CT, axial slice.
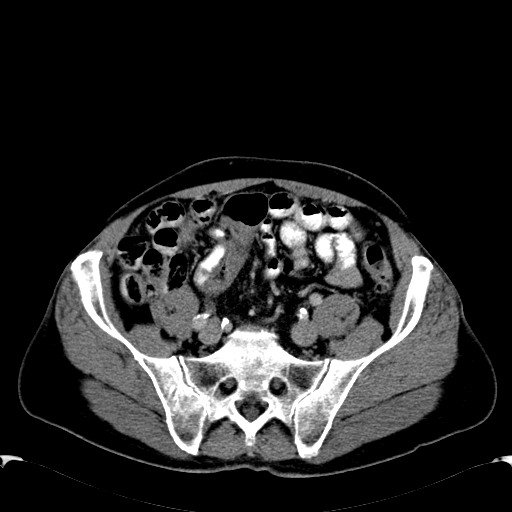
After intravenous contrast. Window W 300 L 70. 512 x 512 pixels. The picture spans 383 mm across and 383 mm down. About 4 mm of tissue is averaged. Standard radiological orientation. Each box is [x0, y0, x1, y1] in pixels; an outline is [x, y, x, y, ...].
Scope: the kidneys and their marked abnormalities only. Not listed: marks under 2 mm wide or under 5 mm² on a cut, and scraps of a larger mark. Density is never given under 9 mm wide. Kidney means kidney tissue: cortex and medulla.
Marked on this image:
The slice lies below the level of the kidneys, by roughly 8 cm; no kidney tissue is cut.